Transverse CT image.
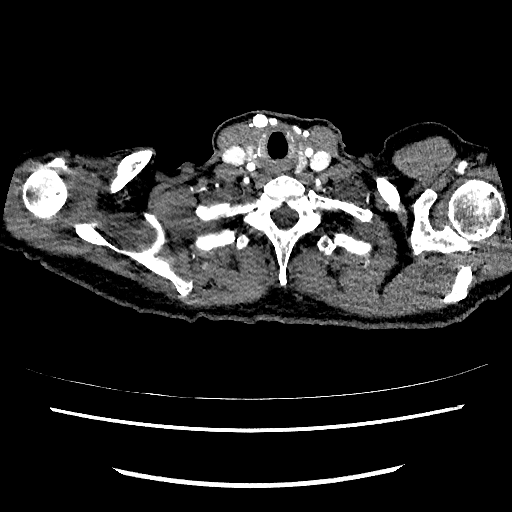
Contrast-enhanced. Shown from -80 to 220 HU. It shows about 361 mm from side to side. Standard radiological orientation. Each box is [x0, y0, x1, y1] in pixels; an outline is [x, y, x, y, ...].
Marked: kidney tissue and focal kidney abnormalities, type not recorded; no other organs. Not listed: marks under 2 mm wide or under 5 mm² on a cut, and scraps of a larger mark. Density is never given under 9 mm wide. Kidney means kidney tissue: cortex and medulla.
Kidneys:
This slice is roughly 23 cm above the level of the kidneys and shows no kidney.